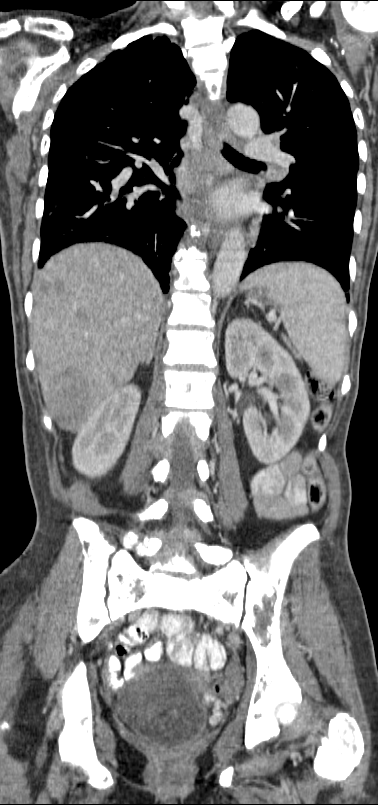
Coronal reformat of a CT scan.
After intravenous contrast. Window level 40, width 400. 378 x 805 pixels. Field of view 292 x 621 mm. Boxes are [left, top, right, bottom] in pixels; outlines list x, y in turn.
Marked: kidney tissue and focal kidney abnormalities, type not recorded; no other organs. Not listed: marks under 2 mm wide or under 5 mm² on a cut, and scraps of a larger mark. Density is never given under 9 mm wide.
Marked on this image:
The right renal parenchyma is at [70, 381, 143, 475]. Left kidney tissue: [224, 319, 311, 467].
No focal abnormality is recorded in either kidney on this cut.